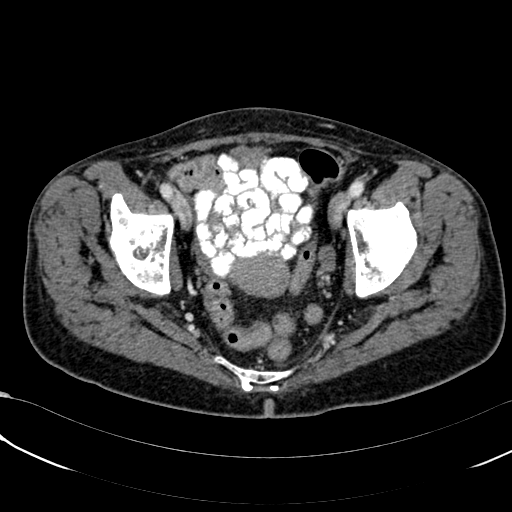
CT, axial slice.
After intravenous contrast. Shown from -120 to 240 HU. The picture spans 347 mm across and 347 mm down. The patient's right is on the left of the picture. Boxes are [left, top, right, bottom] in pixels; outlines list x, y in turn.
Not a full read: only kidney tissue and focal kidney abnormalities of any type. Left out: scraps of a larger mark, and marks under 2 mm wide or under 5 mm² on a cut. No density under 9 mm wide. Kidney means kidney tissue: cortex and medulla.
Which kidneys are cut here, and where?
The slice lies below the level of the kidneys, by roughly 12 cm; no kidney tissue is cut.
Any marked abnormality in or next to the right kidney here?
No.
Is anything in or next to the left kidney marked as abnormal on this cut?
No.